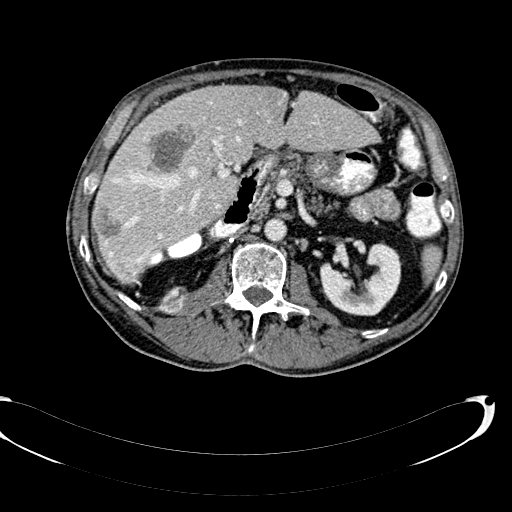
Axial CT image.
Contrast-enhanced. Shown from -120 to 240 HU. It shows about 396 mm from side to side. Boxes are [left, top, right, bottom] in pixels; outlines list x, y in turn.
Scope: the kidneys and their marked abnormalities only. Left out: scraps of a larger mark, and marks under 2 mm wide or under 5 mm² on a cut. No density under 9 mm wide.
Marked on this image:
The right renal fossa holds no kidney. Left kidney tissue: outline [378, 243, 383, 243, 396, 251, 398, 258, 400, 259, 401, 278, 397, 290, 394, 293, 392, 299, 378, 314, 362, 315, 344, 312, 343, 310, 337, 308, 332, 304, 326, 296, 325, 292, 323, 291, 321, 279, 322, 265, 328, 264, 337, 272, 343, 274, 344, 278, 352, 283, 353, 290, 357, 293, 361, 293, 365, 290, 365, 282, 378, 271, 378, 269, 374, 265, 368, 264, 367, 262, 368, 255, 370, 254, 370, 248, 374, 244], cut through its mid portion.
No focal abnormality is marked in the left kidney on this image.